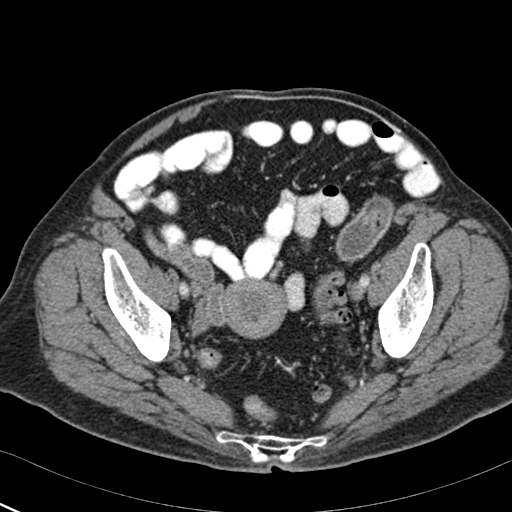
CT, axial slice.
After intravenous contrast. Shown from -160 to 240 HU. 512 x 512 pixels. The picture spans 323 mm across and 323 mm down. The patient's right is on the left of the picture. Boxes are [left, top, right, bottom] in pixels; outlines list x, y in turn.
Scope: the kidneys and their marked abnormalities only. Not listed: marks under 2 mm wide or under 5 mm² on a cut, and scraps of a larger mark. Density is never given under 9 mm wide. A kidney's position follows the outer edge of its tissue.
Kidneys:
The slice lies below the level of the kidneys, by about 12 cm; no kidney tissue is cut.